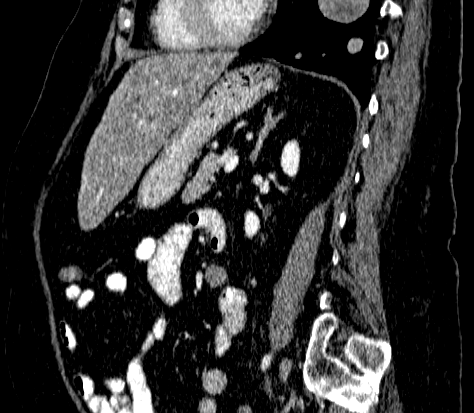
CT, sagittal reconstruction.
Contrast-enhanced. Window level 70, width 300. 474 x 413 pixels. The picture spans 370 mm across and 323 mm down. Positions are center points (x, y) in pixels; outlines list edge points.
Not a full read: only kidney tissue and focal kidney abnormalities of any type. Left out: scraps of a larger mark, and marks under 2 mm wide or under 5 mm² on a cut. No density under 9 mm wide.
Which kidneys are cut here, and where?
Left kidney tissue: in two parts, outline (247, 211) (253, 211) (255, 213) (256, 218) (258, 221) (257, 228) (255, 231) (255, 236) (249, 236) (246, 230) (245, 213) and outline (291, 142) (297, 143) (300, 156) (300, 159) (298, 161) (298, 167) (295, 175) (288, 175) (282, 167) (283, 152) (287, 145).
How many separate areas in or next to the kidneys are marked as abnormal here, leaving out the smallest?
None.
The left kidney shows no marked focal abnormality here.